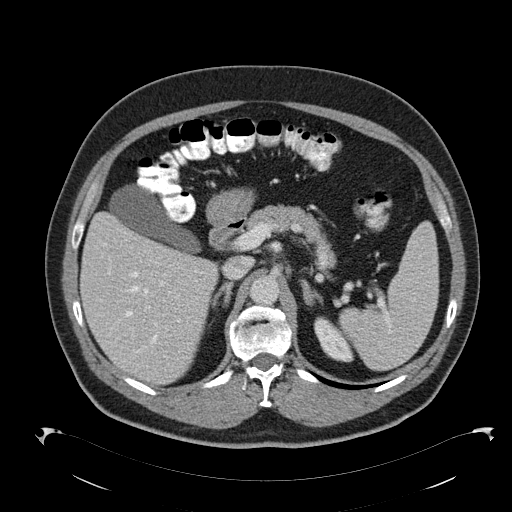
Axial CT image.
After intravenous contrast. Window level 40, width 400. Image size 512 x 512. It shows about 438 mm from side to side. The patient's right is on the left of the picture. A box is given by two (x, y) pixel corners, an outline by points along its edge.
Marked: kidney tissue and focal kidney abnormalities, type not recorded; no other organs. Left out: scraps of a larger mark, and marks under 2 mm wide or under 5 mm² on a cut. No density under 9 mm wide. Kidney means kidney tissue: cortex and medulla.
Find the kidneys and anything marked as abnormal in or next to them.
The right kidney is not seen on this cut. The left renal parenchyma is at (313, 317)-(355, 364), cut through its upper third.
The left kidney shows no marked lesion here.